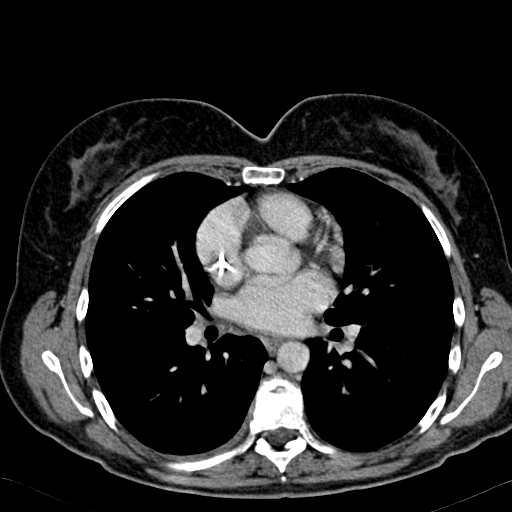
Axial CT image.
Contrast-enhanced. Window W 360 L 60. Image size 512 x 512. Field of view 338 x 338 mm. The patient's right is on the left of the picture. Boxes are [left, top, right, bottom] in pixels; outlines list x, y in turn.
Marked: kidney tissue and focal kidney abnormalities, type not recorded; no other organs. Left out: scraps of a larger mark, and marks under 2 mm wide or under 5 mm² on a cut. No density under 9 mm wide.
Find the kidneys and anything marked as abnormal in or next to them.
This slice is roughly 10 cm above the level of the kidneys and shows no kidney.